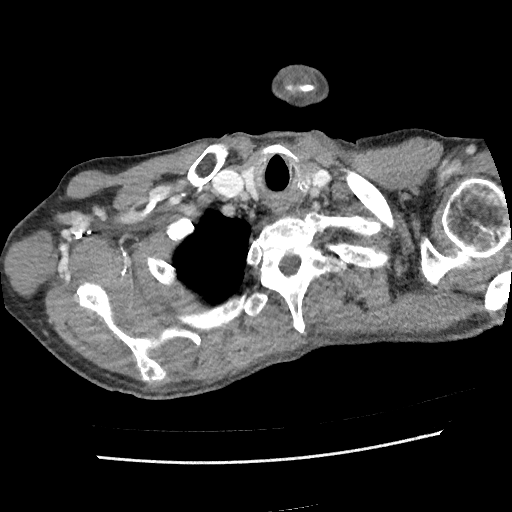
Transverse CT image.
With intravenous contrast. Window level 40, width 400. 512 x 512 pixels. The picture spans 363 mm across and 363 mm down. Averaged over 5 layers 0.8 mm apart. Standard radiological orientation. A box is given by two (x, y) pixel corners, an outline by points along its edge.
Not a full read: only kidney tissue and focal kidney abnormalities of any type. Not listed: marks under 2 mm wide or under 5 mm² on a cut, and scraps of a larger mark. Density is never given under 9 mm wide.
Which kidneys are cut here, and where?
This slice is roughly 21 cm above the level of the kidneys and shows no kidney.
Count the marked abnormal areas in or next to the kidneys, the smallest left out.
None.